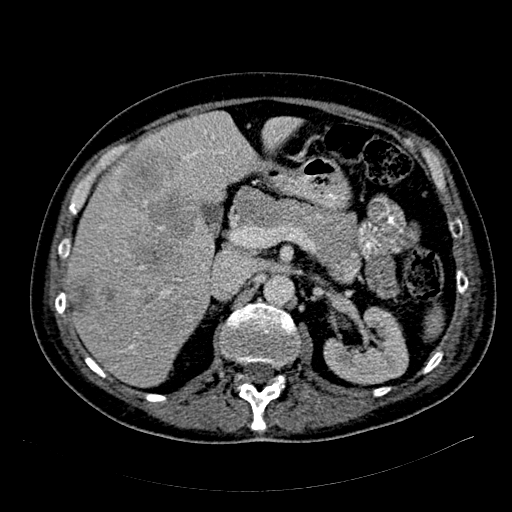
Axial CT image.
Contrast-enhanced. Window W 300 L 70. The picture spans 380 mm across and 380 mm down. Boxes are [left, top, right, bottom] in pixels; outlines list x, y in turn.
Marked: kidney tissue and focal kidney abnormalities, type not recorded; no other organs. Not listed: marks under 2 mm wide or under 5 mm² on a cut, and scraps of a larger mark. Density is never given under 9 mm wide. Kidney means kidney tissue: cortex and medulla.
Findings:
No right kidney on this image. Left kidney tissue: outline [372, 306, 378, 306, 380, 309, 391, 312, 395, 317, 401, 328, 401, 333, 409, 352, 409, 368, 401, 376, 386, 383, 359, 384, 340, 377, 328, 366, 324, 357, 324, 347, 328, 339, 336, 337, 344, 344, 345, 348, 353, 354, 359, 355, 367, 349, 378, 348, 381, 344, 379, 337, 376, 332, 372, 329, 369, 329, 365, 323, 366, 311], cut through its interpolar region.
No focal lesion is recorded in the left kidney on this cut.